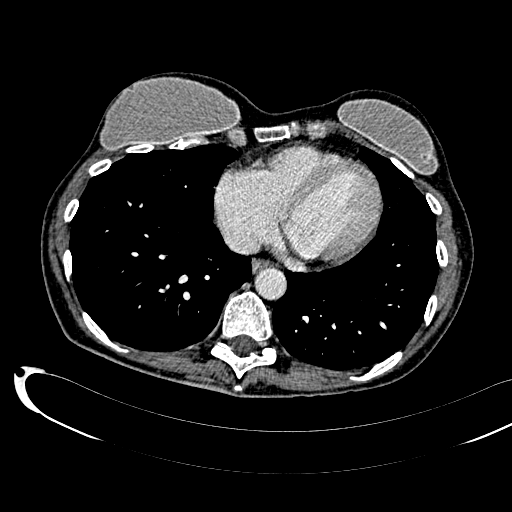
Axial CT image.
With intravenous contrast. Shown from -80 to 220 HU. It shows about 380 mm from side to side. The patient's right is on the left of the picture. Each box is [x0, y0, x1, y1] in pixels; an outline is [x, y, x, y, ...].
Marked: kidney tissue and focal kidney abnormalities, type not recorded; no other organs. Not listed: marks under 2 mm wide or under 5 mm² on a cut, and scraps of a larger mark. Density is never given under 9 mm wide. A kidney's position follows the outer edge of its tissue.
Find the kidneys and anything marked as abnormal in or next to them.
No kidney is on this slice, which lies roughly 5 cm above the level of the kidneys.